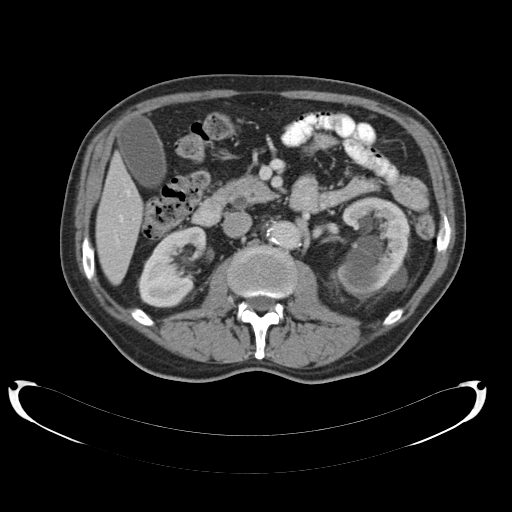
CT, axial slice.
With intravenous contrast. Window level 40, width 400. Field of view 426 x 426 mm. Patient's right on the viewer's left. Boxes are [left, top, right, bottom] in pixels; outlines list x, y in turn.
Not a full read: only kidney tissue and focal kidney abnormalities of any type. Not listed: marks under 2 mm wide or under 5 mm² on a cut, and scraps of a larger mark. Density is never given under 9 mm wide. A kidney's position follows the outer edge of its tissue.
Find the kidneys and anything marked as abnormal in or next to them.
The right renal parenchyma is at [138, 225, 208, 310]. Left kidney tissue: outline [364, 199, 380, 199, 387, 201, 398, 207, 402, 211, 408, 222, 409, 235, 404, 259, 398, 270, 384, 286, 384, 290, 380, 292, 377, 291, 372, 294, 358, 294, 357, 296, 352, 296, 352, 293, 354, 292, 350, 290, 346, 290, 345, 287, 340, 283, 339, 273, 339, 272, 337, 274, 337, 270, 340, 266, 344, 265, 342, 275, 345, 282, 348, 285, 360, 290, 362, 290, 366, 287, 371, 287, 378, 280, 376, 277, 376, 271, 382, 260, 382, 255, 385, 248, 383, 240, 385, 235, 389, 231, 389, 227, 386, 220, 382, 216, 376, 214, 366, 216, 356, 226, 348, 224, 345, 219, 343, 219, 343, 214, 348, 207].
Focal lesion of the left kidney, posteromedial part, 47 by 34 mm, outline [368, 235, 372, 235, 376, 238, 383, 240, 383, 257, 376, 272, 376, 276, 378, 278, 377, 283, 372, 285, 372, 287, 367, 287, 363, 290, 359, 290, 345, 283, 342, 276, 342, 270, 349, 257, 348, 254, 350, 251, 359, 246, 359, 238]; mean about 15 HU, darker than the nearby kidney tissue (about 75 HU). Focal lesion of the left kidney, 11 by 5 mm, at [356, 293, 372, 301]. Focal lesion of the left kidney, 26 by 15 mm, outline [400, 265, 405, 266, 408, 273, 408, 282, 406, 287, 403, 290, 394, 293, 384, 290, 384, 285, 398, 269]; attenuation near 10 HU, close to water in density, hypodense to the adjacent parenchyma (125 HU).
The right kidney shows no marked focal lesion here.